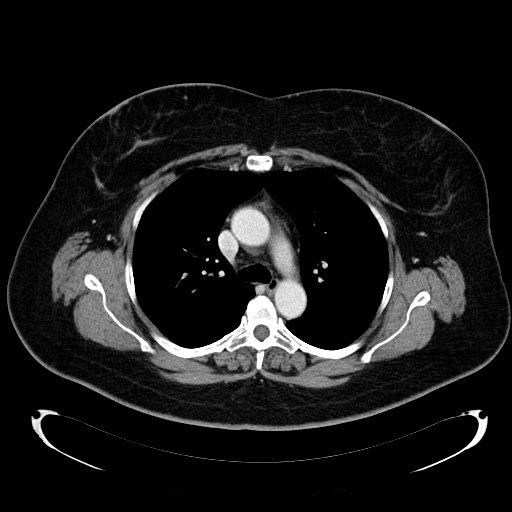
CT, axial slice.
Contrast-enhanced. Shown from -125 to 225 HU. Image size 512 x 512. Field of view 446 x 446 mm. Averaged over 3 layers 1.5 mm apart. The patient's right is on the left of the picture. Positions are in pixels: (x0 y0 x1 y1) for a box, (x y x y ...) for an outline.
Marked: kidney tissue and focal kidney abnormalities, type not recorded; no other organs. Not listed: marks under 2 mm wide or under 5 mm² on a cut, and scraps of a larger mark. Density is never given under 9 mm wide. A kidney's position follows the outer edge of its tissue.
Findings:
No kidney is on this slice, which lies about 18 cm above the level of the kidneys.